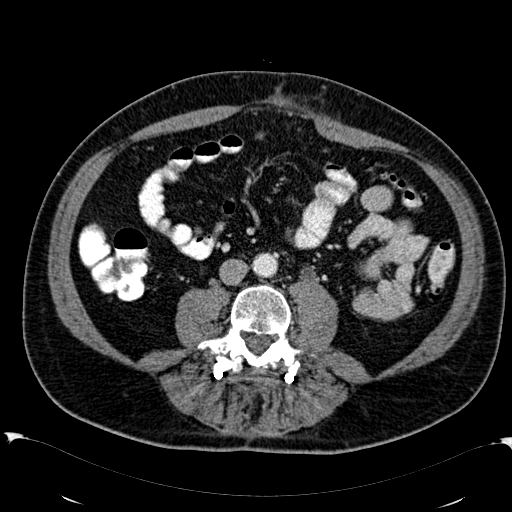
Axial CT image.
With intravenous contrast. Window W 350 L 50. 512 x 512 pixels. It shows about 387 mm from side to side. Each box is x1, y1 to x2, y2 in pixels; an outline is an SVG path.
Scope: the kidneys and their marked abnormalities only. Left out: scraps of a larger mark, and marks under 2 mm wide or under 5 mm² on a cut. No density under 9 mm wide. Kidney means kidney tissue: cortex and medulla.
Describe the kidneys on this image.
No kidney is on this slice, which lies less than 3 cm below the level of the kidneys.